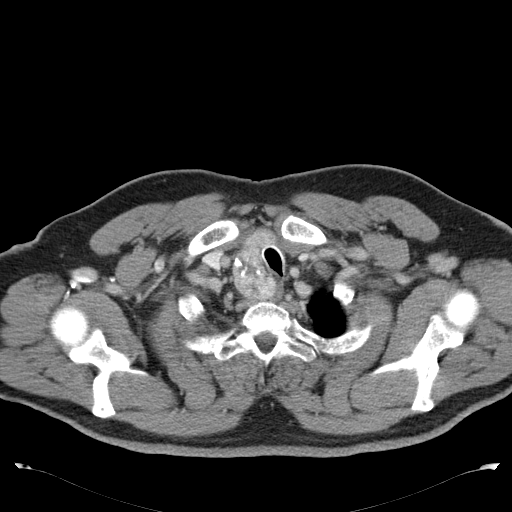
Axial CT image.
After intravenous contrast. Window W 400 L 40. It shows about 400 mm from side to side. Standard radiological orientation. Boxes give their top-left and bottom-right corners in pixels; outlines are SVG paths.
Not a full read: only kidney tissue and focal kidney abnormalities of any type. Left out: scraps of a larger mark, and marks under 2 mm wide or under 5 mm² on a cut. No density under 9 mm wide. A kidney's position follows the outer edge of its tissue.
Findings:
This slice is roughly 27 cm above the level of the kidneys and shows no kidney.